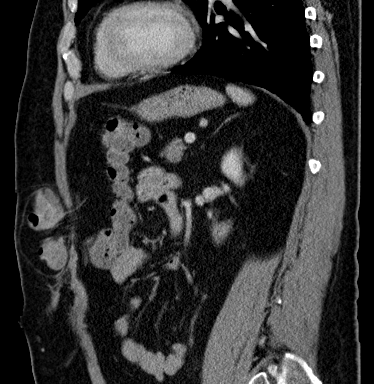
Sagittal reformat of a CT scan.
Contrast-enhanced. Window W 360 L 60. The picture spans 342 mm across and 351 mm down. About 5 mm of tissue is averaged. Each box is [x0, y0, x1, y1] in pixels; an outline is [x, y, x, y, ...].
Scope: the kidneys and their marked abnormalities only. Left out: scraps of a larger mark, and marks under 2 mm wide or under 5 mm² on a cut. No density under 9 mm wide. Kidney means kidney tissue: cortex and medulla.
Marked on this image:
Left kidney tissue: in two parts, outline [223, 223, 229, 224, 227, 231, 228, 235, 226, 237, 217, 237, 219, 226, 222, 225] and outline [231, 150, 235, 150, 237, 152, 242, 161, 242, 171, 240, 173, 241, 180, 237, 184, 224, 174, 221, 165, 221, 161, 225, 154, 228, 151].
No lesion is recorded in the left kidney on this cut.